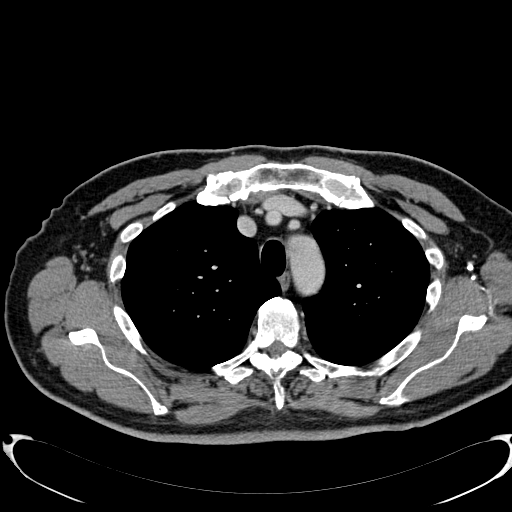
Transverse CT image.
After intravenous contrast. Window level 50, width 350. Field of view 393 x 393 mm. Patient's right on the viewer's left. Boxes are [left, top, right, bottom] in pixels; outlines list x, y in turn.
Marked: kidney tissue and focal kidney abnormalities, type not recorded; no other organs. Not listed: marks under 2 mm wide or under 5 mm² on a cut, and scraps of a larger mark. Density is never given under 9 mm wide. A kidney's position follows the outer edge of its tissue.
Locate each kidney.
No kidney is on this slice, which lies about 24 cm above the level of the kidneys.
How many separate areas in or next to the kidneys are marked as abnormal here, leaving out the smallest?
None.